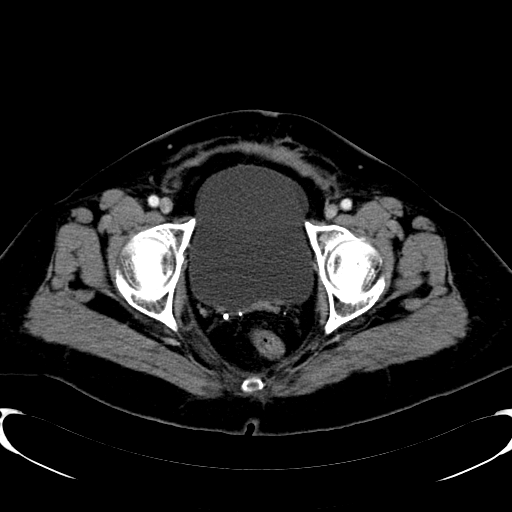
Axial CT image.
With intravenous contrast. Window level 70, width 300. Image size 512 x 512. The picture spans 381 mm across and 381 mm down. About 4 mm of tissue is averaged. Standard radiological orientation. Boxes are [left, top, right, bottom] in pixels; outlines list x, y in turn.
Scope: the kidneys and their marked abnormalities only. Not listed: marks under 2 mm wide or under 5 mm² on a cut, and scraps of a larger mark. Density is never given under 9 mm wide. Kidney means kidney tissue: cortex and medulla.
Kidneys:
The slice lies below the level of the kidneys, by roughly 15 cm; no kidney tissue is cut.